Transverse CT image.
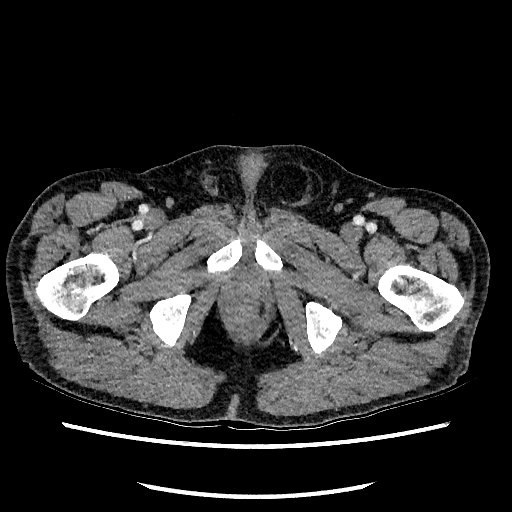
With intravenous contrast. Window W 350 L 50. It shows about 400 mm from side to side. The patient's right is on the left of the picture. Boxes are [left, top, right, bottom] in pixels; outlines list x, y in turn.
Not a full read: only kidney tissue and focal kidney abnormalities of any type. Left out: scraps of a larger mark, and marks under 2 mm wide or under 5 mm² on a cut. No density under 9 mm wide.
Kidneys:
The slice lies below the level of the kidneys, by about 22 cm; no kidney tissue is cut.